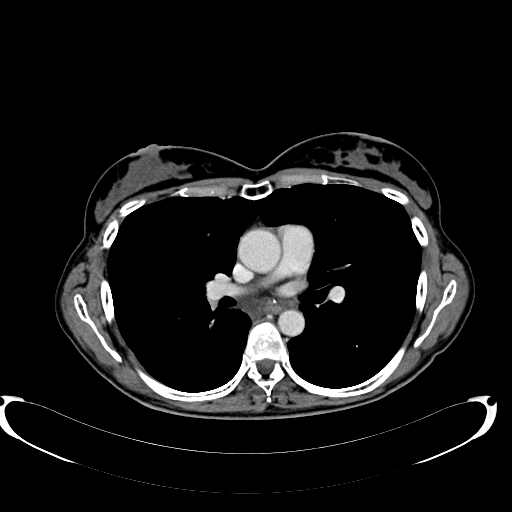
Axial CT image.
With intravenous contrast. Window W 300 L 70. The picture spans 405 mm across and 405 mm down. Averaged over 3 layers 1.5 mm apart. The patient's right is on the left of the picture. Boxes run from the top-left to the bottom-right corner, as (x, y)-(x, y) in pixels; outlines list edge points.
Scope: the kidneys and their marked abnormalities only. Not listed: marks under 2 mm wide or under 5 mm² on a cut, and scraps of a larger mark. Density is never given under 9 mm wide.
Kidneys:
This slice is roughly 15 cm above the level of the kidney and shows no kidney.